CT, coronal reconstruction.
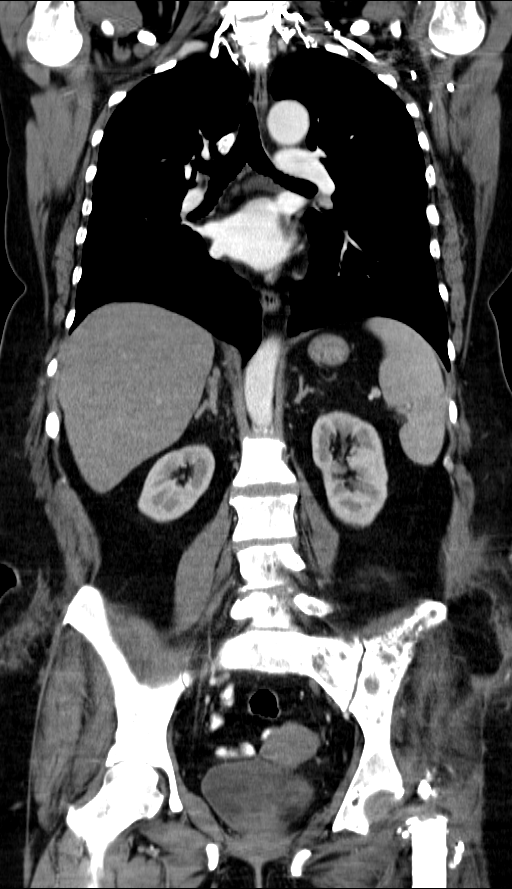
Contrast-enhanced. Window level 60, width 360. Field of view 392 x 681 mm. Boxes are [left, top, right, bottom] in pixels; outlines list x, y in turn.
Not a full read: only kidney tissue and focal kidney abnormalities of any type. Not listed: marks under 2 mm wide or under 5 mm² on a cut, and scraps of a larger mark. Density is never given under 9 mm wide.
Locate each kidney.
Right kidney [136, 442, 217, 524]. Left kidney tissue: [310, 409, 389, 528].
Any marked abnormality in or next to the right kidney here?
No. No focal lesion is recorded in the right kidney on this cut.
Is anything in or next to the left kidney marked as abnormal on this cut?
No. No focal lesion is recorded in the left kidney on this cut.